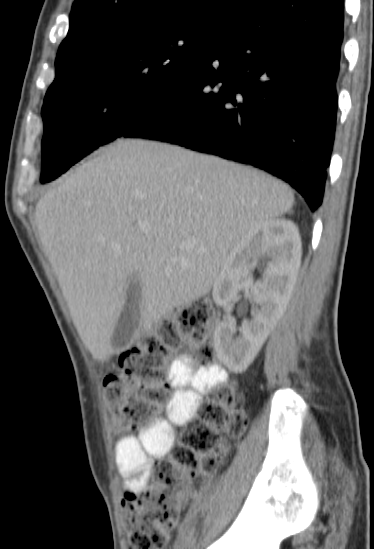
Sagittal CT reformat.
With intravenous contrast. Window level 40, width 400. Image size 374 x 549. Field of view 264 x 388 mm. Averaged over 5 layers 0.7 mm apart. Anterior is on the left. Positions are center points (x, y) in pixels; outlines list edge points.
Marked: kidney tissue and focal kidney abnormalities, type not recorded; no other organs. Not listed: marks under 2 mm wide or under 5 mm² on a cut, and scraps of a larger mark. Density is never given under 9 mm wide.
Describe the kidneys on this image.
Right kidney tissue: outline (272, 219) (288, 219) (294, 224) (298, 230) (301, 237) (302, 247) (300, 270) (287, 309) (280, 322) (274, 331) (270, 334) (269, 339) (259, 351) (253, 363) (248, 369) (242, 373) (234, 373) (229, 371) (218, 359) (214, 345) (215, 327) (222, 321) (224, 316) (232, 316) (237, 319) (234, 324) (236, 330) (234, 334) (238, 337) (241, 334) (239, 328) (241, 326) (242, 320) (245, 318) (251, 319) (259, 309) (255, 304) (248, 302) (241, 292) (239, 293) (233, 300) (224, 307) (219, 306) (213, 300) (212, 297) (214, 280) (220, 273) (221, 266) (223, 263) (232, 253) (246, 233) (256, 225).
No focal abnormality is marked in the right kidney on this image.